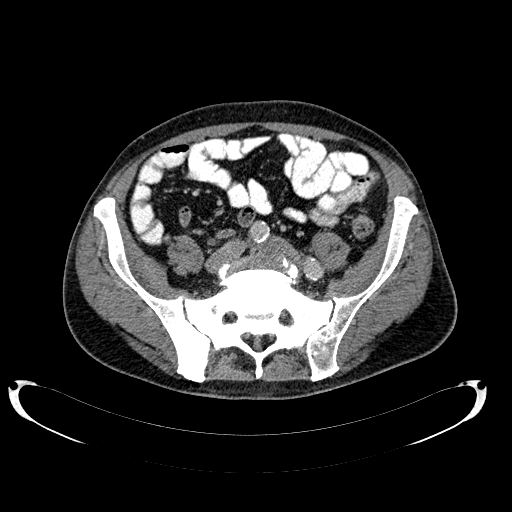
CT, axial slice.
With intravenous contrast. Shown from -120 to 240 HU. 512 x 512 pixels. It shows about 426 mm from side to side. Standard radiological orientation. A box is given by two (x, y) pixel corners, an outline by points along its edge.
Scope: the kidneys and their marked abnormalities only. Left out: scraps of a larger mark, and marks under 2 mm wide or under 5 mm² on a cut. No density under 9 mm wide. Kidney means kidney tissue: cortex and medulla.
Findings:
The slice lies below the level of the kidneys, by about 6 cm; no kidney tissue is cut.